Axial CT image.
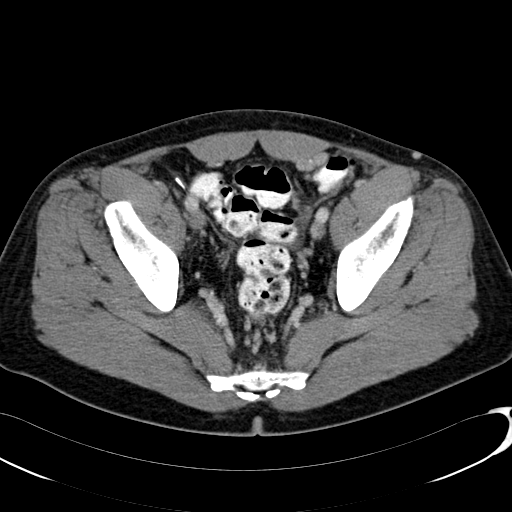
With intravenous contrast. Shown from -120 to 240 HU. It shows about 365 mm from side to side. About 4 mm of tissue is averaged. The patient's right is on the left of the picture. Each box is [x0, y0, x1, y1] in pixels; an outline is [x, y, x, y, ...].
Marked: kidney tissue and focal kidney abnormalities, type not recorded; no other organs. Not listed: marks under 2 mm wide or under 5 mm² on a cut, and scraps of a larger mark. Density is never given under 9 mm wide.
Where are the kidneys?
The slice lies below the level of the kidneys, by about 15 cm; no kidney tissue is cut.
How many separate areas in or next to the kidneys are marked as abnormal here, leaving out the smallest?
None.